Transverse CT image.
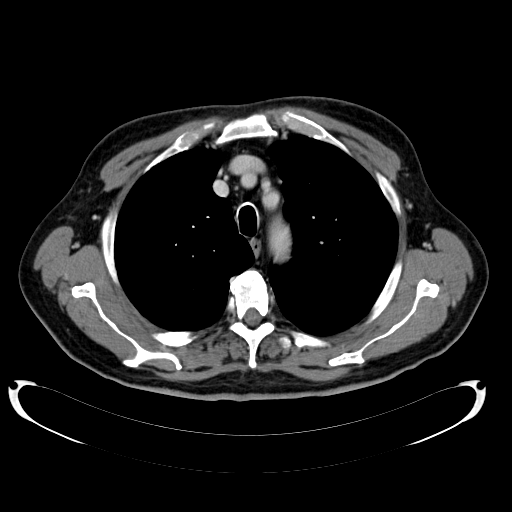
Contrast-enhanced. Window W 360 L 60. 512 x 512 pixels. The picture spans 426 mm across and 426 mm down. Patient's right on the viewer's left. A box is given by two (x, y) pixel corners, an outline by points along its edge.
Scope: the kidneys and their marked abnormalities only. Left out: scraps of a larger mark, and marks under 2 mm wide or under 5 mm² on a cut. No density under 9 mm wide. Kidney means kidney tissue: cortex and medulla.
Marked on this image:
This slice is about 21 cm above the level of the kidneys and shows no kidney.